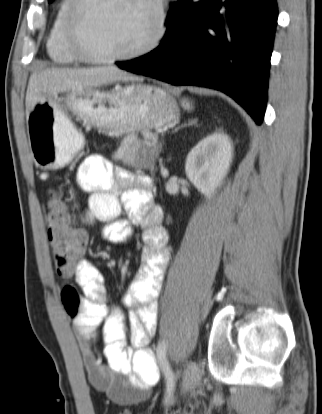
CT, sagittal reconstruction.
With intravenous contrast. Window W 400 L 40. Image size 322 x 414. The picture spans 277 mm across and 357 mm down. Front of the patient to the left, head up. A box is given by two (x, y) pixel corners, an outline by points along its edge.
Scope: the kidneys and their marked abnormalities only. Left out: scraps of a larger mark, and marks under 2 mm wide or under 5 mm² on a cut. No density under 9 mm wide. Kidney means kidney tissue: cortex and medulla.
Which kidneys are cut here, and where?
The left renal parenchyma is at (183, 129)-(235, 198).
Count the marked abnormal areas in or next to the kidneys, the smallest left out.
None.
The left kidney shows no marked focal lesion here.